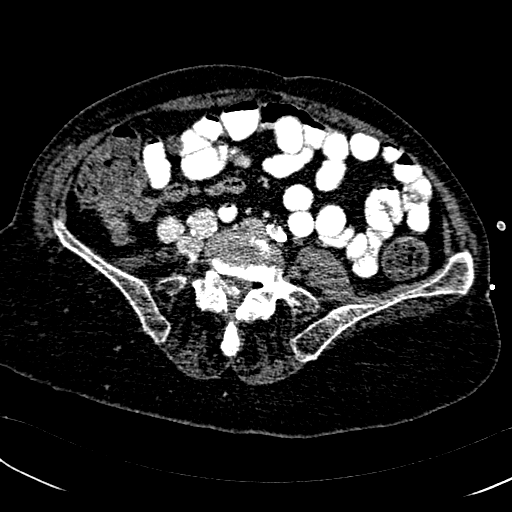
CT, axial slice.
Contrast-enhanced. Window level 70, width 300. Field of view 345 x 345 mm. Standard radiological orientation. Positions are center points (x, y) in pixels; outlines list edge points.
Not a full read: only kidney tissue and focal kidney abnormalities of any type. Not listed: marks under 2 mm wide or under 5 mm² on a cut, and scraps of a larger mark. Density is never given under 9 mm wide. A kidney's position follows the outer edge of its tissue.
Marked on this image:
No kidney is on this slice, which lies roughly 6 cm below the level of the kidney.